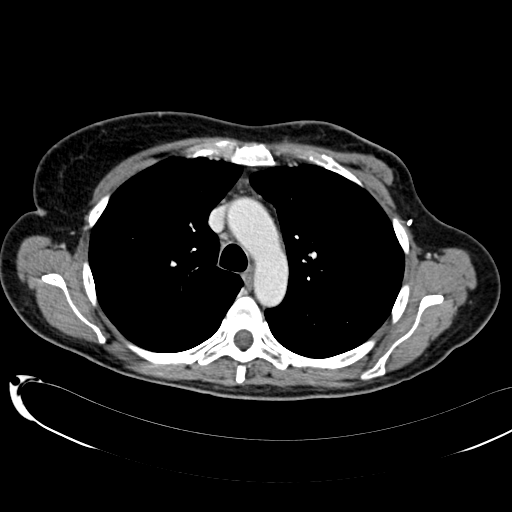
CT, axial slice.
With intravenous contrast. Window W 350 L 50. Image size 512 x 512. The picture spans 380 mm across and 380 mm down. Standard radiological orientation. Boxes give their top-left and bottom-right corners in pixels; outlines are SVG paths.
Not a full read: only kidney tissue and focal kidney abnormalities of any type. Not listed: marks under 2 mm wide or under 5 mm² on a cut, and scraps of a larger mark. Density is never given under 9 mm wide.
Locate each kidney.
This slice is roughly 18 cm above the level of the kidneys and shows no kidney.
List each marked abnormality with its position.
None.